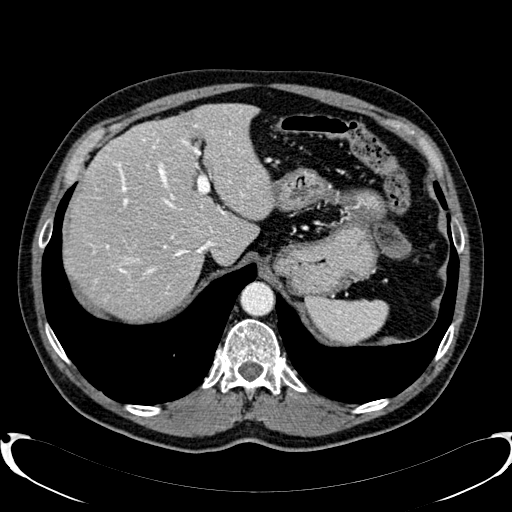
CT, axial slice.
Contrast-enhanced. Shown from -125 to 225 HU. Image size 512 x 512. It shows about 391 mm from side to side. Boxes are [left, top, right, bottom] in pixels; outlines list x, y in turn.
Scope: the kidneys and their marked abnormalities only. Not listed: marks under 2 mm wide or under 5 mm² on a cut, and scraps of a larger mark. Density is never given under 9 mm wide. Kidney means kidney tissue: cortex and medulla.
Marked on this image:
The slice lies above the level of the kidney, by roughly 4 cm; no kidney tissue is cut.